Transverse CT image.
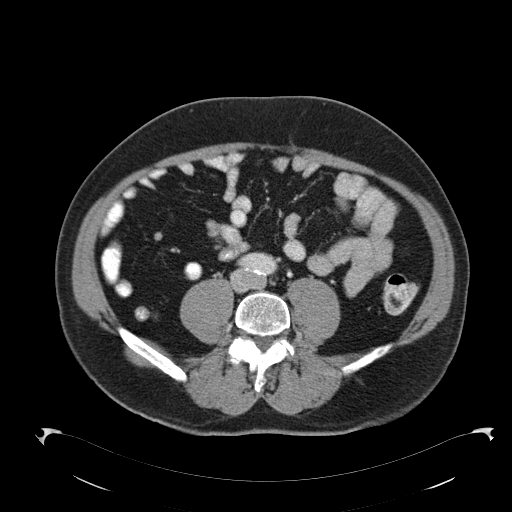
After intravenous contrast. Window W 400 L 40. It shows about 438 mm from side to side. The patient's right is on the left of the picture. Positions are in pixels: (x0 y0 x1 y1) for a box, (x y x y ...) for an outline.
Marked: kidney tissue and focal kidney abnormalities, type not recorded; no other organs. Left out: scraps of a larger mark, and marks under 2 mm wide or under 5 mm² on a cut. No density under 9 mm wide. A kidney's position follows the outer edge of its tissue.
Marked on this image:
No kidney is on this slice, which lies less than 3 cm below the level of the kidneys.